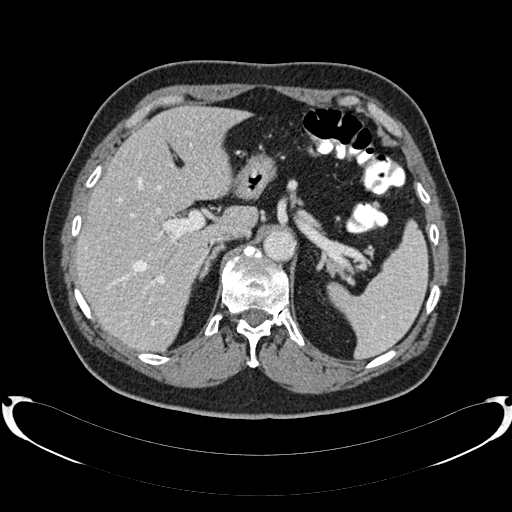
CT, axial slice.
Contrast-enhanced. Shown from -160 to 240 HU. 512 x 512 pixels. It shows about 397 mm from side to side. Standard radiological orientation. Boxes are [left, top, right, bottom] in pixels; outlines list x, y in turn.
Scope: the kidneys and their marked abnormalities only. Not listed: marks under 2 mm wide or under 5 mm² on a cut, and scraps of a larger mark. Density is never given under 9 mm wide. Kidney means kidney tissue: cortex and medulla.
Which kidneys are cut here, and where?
The slice lies above the level of the kidneys, by less than 3 cm; no kidney tissue is cut.
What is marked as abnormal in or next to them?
None.